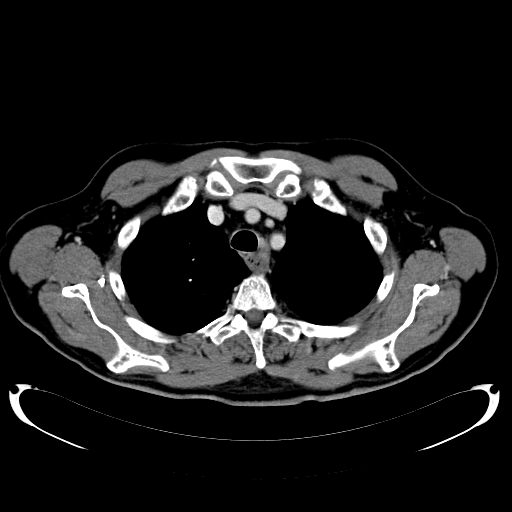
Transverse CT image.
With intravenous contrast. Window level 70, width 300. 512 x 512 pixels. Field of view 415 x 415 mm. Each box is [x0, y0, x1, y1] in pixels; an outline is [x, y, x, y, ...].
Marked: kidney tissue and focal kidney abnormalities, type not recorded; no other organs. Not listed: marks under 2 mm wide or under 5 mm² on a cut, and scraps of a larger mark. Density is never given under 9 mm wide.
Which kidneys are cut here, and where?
This slice is roughly 21 cm above the level of the kidneys and shows no kidney.
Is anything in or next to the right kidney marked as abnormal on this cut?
No.
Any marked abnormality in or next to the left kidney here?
No.